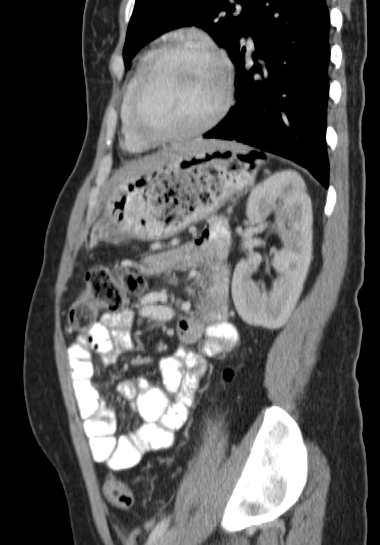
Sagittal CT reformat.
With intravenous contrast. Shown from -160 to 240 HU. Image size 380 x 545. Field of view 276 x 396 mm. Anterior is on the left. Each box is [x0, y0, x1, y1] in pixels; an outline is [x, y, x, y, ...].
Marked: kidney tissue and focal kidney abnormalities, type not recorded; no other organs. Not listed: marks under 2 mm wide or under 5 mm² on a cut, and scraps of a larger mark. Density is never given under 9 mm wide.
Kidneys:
Left kidney tissue: outline [285, 169, 293, 169, 301, 174, 306, 183, 308, 195, 310, 197, 310, 203, 313, 211, 313, 244, 311, 263, 303, 290, 299, 296, 293, 314, 287, 323, 281, 328, 277, 330, 268, 330, 260, 326, 250, 326, 242, 320, 237, 312, 234, 303, 232, 293, 232, 281, 233, 273, 237, 263, 244, 258, 250, 259, 252, 268, 252, 279, 256, 282, 261, 283, 262, 288, 264, 290, 269, 290, 271, 288, 271, 281, 278, 277, 275, 276, 275, 266, 272, 257, 278, 250, 282, 248, 283, 241, 279, 232, 284, 227, 287, 226, 287, 222, 285, 220, 277, 220, 273, 213, 272, 213, 266, 221, 249, 221, 247, 211, 250, 193, 261, 182, 270, 177, 272, 174, 279, 171, 283, 171].
No focal abnormality is marked in the left kidney on this image.